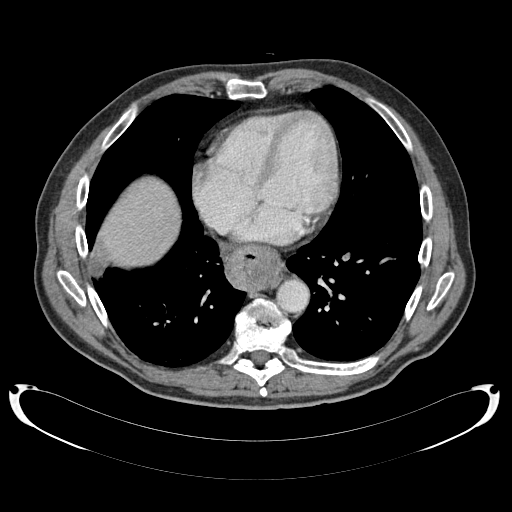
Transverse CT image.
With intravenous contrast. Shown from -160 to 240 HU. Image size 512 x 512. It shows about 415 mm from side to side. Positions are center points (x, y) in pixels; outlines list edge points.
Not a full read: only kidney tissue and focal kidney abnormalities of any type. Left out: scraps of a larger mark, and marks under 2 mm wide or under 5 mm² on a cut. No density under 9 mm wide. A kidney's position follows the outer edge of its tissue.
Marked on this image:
This slice is about 9 cm above the level of the kidneys and shows no kidney.